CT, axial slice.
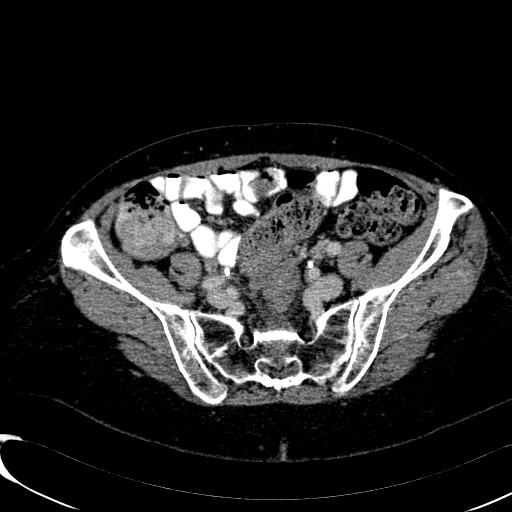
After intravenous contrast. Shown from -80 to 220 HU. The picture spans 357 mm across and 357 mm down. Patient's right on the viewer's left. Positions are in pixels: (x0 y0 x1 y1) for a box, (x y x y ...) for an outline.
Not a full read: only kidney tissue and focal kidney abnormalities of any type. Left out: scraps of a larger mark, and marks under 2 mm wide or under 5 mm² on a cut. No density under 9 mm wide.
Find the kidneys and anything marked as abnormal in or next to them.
This slice is roughly 9 cm below the level of the kidneys and shows no kidney.